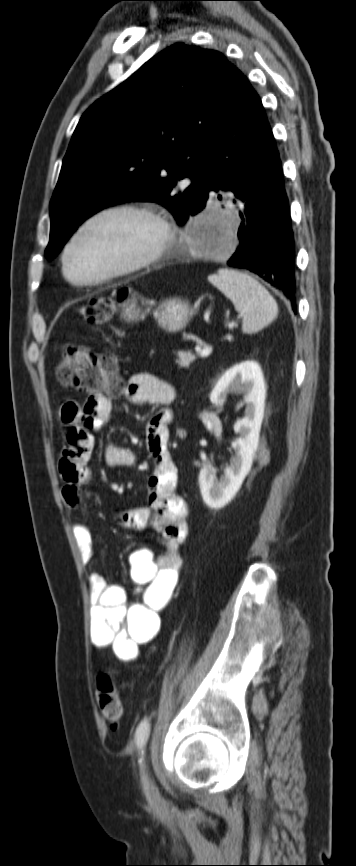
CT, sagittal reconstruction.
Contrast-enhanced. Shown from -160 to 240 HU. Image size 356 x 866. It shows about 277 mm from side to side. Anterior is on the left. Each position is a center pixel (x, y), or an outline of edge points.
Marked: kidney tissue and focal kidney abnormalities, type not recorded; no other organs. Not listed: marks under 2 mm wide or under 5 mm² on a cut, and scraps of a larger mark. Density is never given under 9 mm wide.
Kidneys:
Left kidney tissue: outline (247, 360) (256, 360) (261, 365) (267, 393) (264, 406) (263, 420) (259, 433) (258, 445) (256, 453) (253, 455) (254, 459) (251, 468) (237, 494) (222, 509) (214, 510) (210, 509) (206, 505) (202, 497) (199, 487) (200, 472) (202, 468) (207, 468) (211, 470) (211, 474) (212, 469) (216, 469) (214, 475) (218, 480) (219, 480) (226, 471) (234, 455) (233, 442) (238, 436) (234, 432) (234, 426) (236, 420) (245, 413) (246, 397) (240, 391) (236, 391) (227, 394) (224, 403) (222, 404) (212, 403) (210, 394) (212, 388) (226, 371) (226, 369) (236, 363).
The left kidney has a lesion of 24 by 13 mm, posterior mid portion, at center (259, 459); mean about 65 HU, lower than the kidney tissue beside it (about 185 HU).